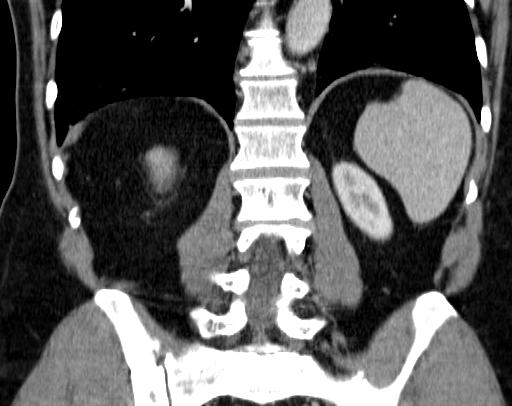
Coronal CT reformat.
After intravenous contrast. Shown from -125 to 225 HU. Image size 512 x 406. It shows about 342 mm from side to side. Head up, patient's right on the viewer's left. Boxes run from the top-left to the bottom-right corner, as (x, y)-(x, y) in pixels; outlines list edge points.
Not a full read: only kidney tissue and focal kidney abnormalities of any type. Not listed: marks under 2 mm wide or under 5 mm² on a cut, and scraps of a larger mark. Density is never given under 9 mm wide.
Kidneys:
Right kidney tissue: (145, 145)-(178, 187). Left kidney (332, 160)-(394, 242).
No abnormality is recorded in either kidney on this cut.